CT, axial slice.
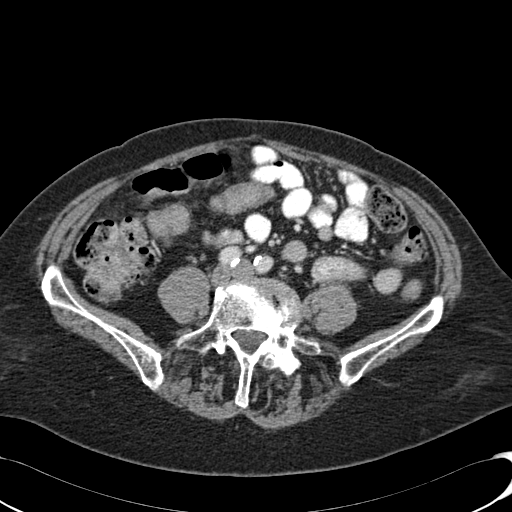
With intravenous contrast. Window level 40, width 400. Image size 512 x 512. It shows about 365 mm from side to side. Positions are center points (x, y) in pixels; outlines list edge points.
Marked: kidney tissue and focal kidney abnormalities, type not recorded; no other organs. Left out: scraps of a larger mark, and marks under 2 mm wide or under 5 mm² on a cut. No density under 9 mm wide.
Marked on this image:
This slice is less than 3 cm below the level of the kidneys and shows no kidney.